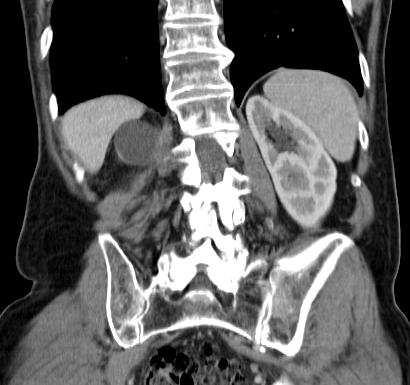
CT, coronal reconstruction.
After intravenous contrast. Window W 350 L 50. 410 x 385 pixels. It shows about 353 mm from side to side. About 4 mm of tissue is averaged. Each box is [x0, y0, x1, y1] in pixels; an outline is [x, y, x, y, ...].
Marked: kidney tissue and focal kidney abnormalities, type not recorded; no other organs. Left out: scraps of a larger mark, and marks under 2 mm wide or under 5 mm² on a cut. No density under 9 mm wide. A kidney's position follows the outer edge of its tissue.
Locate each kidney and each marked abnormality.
No right kidney tissue is outlined on this cut, only the focal abnormality. Left kidney tissue: [243, 92, 339, 231].
- Focal abnormality of the right kidney, 42 x 38 mm, outline [130, 119, 137, 119, 154, 126, 157, 131, 157, 134, 160, 137, 159, 147, 156, 149, 158, 152, 157, 156, 152, 162, 148, 164, 131, 164, 126, 162, 115, 146, 115, 132, 121, 124]; about 5 HU inside, near water density.
- Left renal focal abnormality, at [305, 232, 313, 236]; seen only at its margin on this cut.